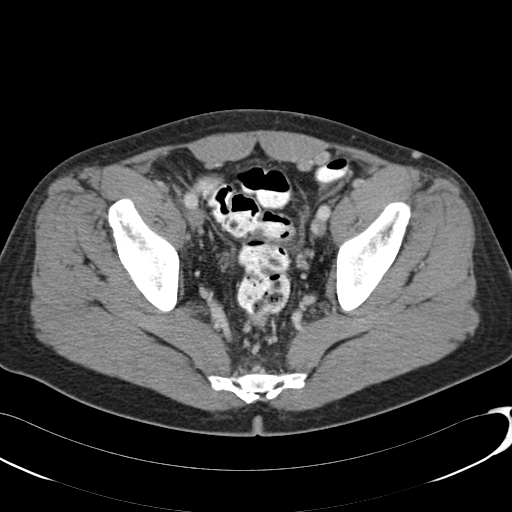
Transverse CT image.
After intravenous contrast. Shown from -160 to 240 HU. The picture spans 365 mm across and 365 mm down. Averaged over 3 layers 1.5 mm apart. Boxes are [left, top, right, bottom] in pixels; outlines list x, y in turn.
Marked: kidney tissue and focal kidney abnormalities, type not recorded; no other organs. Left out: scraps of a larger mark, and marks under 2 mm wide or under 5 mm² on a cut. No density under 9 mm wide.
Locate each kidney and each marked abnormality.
No kidney is on this slice, which lies roughly 15 cm below the level of the kidneys.